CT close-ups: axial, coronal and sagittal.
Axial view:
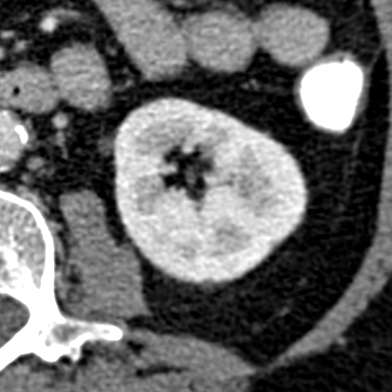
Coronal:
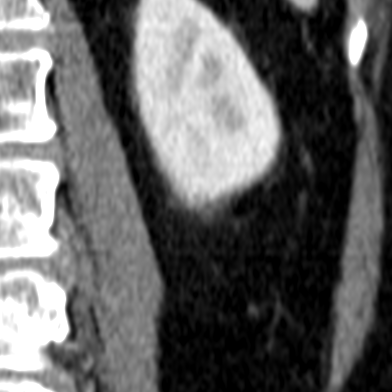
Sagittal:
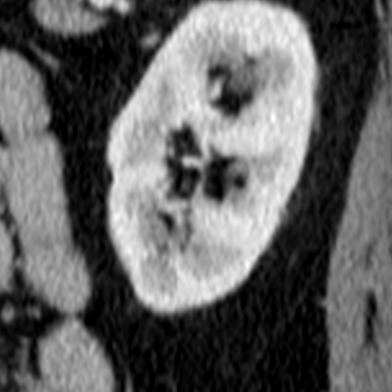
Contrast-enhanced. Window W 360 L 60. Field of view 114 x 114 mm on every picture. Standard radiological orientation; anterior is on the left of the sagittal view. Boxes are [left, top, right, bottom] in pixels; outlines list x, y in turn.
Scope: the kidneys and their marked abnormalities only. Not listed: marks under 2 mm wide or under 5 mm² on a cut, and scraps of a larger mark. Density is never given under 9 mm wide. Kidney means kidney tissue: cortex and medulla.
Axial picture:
Left kidney tissue: [110, 93, 311, 287].
[{"finding": "focal lesion", "kidney": "left", "notes": "smaller than 5 mm in this plane", "location": "[199, 278, 219, 295]"}]
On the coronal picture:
Left kidney tissue: [130, 0, 285, 208].
[{"finding": "focal lesion", "kidney": "left", "notes": "smaller than 5 mm in this plane", "location": "[200, 207, 218, 224]"}]
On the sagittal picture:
Left kidney tissue: [101, 0, 321, 320].
[{"finding": "focal lesion", "kidney": "left", "site": "posterior part", "size": "6 x 4 mm", "location": "[276, 207, 297, 226]"}]
The focal lesion at [199, 278, 219, 295] (axial), [200, 207, 218, 224] (coronal) and [276, 207, 297, 226] (sagittal) is one and the same: left kidney, posterior part, at the junction of the lower third and middle third, under 5 mm on the axial cut.